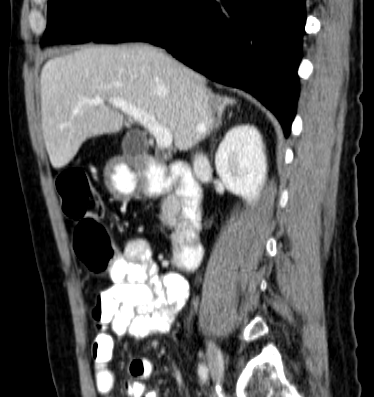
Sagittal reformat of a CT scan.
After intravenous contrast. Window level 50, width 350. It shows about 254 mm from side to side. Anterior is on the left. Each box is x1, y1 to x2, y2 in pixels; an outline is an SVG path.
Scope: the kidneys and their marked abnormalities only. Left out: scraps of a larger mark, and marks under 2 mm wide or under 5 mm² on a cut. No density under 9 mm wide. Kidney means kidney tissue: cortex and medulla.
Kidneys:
The right renal parenchyma is at x1=213 y1=122 x2=271 y2=203.
The right kidney shows no marked focal abnormality here.